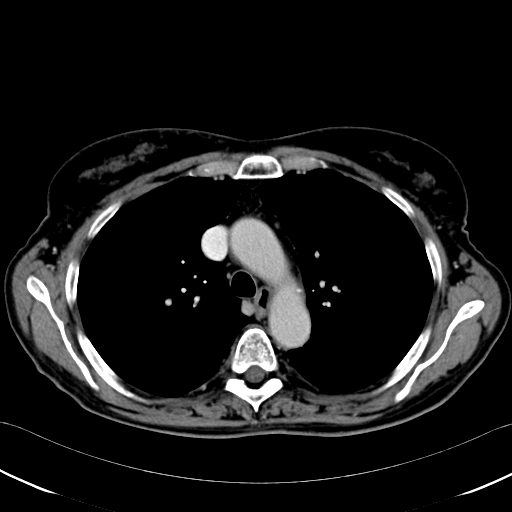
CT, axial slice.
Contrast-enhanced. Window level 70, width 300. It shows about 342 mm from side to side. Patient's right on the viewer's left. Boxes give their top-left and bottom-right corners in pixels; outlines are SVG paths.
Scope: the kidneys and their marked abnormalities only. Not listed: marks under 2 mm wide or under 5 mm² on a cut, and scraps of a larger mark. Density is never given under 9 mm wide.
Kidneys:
The slice lies above the level of the kidneys, by roughly 18 cm; no kidney tissue is cut.